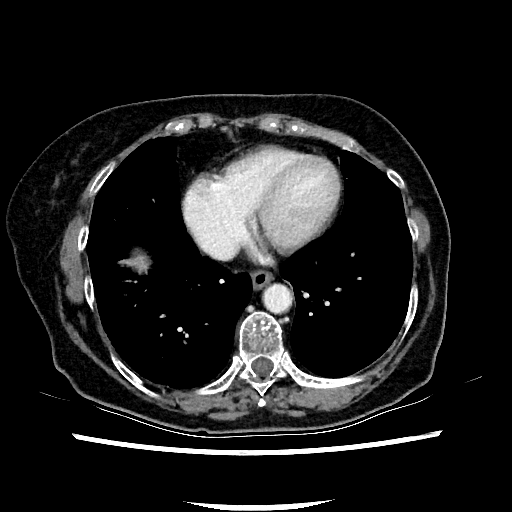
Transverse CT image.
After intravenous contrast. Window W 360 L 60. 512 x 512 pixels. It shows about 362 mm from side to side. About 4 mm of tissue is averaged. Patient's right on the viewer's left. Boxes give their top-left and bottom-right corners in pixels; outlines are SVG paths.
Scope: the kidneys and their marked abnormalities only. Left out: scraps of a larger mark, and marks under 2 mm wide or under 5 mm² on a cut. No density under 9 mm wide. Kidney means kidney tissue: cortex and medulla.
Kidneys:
No kidney is on this slice, which lies about 8 cm above the level of the kidneys.